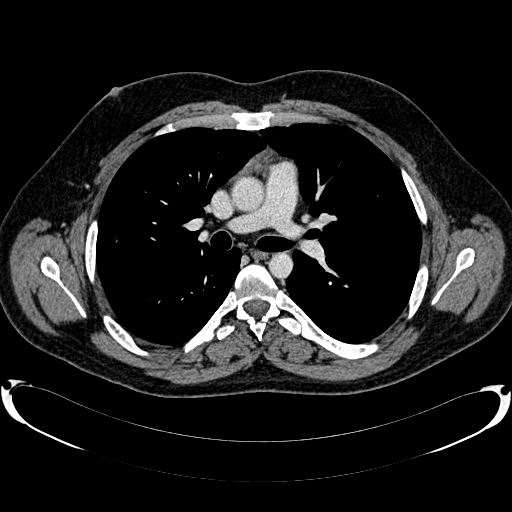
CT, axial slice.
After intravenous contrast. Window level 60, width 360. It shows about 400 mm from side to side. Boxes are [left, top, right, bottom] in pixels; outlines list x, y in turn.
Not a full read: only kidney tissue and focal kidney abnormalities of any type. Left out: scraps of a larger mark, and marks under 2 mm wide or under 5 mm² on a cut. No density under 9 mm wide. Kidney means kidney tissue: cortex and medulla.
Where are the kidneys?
This slice is roughly 18 cm above the level of the kidneys and shows no kidney.
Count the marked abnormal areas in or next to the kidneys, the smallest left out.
None.